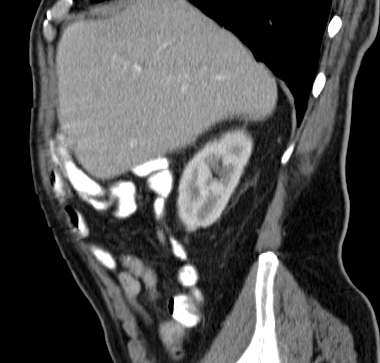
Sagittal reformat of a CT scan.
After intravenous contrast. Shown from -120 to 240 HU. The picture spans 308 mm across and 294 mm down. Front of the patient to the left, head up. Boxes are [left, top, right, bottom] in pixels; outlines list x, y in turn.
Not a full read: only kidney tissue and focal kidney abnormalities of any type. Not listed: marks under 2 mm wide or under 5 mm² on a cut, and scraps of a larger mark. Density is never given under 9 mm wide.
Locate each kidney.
Right kidney [176, 129, 254, 233].
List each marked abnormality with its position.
No focal lesion is recorded in the right kidney on this cut.